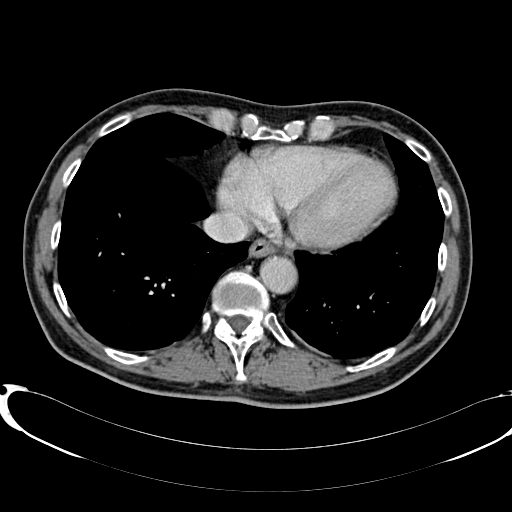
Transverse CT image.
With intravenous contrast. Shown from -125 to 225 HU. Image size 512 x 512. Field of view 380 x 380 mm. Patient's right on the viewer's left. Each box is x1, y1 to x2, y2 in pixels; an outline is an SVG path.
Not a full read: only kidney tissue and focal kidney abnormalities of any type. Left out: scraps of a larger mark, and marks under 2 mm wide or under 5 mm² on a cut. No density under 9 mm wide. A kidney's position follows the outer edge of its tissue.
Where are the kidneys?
No kidney is on this slice, which lies roughly 10 cm above the level of the kidney.
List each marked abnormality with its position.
None.